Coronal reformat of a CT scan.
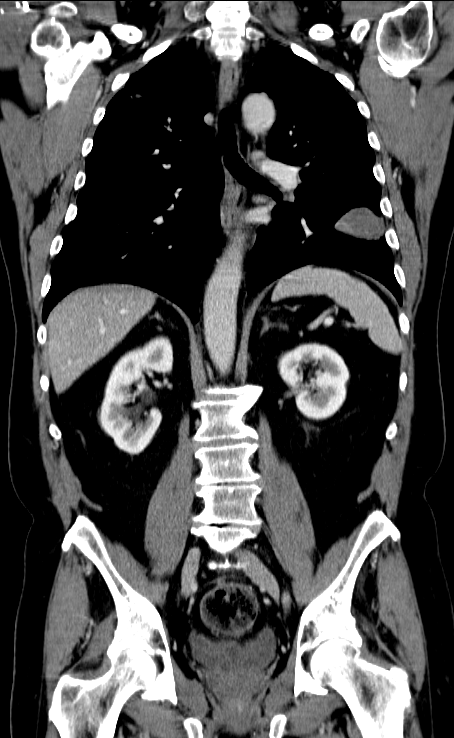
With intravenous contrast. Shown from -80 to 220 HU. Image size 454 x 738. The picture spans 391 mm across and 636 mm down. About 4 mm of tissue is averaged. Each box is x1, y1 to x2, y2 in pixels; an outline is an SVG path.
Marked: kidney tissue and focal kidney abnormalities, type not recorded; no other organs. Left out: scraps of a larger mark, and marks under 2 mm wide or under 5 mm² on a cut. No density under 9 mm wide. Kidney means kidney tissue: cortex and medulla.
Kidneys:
Right kidney x1=98 y1=336 x2=175 y2=457. Left kidney x1=277 y1=341 x2=351 y2=421.
No focal abnormality is marked in either kidney on this image.